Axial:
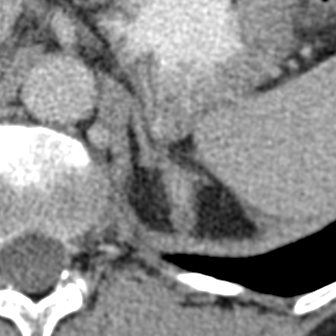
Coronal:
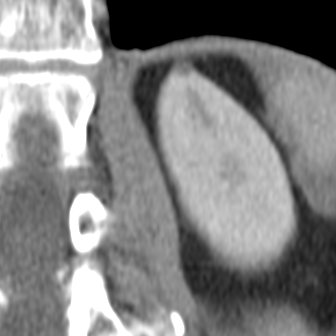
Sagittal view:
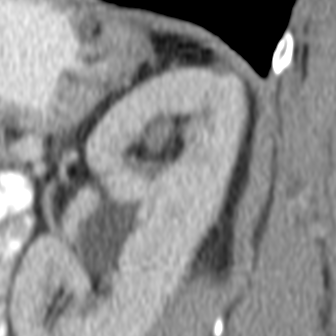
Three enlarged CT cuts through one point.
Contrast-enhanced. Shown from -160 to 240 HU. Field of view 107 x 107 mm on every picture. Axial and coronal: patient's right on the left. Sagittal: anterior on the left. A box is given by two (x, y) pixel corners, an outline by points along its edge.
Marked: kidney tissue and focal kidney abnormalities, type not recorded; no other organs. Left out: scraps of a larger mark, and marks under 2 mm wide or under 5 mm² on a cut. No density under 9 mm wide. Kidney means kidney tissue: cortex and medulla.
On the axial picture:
Left kidney (160, 169)-(196, 214).
| Finding and side | Description | Size on this cut | Attenuation | Position |
|---|---|---|---|---|
| focal abnormality, left kidney | - | 8 x 7 mm | - | (171, 206)-(196, 232) |
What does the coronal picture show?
Left kidney tissue: outline (173, 72) (184, 77) (192, 72) (197, 72) (207, 78) (249, 116) (266, 135) (271, 145) (279, 154) (279, 162) (287, 178) (293, 224) (288, 234) (288, 240) (259, 263) (245, 263) (222, 255) (221, 250) (214, 246) (208, 236) (193, 222) (171, 179) (170, 165) (167, 160) (165, 145) (162, 141) (163, 131) (159, 117) (159, 108) (163, 99) (164, 83).
| Finding and side | Description | Size on this cut | Attenuation | Position |
|---|---|---|---|---|
| focal abnormality, left kidney | upper pole | 6 x 5 mm | - | (171, 59)-(195, 79) |
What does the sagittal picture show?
Left kidney tissue: outline (185, 67) (205, 67) (220, 77) (232, 72) (239, 77) (241, 79) (240, 84) (246, 106) (246, 118) (235, 160) (228, 176) (223, 199) (212, 222) (200, 234) (192, 251) (191, 260) (184, 272) (183, 278) (178, 283) (177, 289) (170, 295) (162, 312) (145, 330) (142, 335) (17, 335) (10, 310) (11, 296) (23, 259) (31, 251) (32, 244) (43, 237) (55, 236) (61, 250) (74, 258) (81, 268) (87, 272) (89, 276) (88, 299) (94, 307) (97, 307) (108, 298) (110, 282) (117, 272) (123, 255) (124, 240) (138, 232) (147, 222) (147, 219) (138, 204) (128, 200) (113, 198) (108, 187) (107, 179) (92, 167) (88, 161) (88, 140) (105, 116) (131, 92) (167, 72) (cut off by the picture's edge).
| Finding and side | Description | Size on this cut | Attenuation | Position |
|---|---|---|---|---|
| focal abnormality, left kidney | upper pole | 6 x 6 mm | - | (208, 58)-(231, 79) |
The focal abnormality at (171, 206)-(196, 232) (axial), (171, 59)-(195, 79) (coronal) and (208, 58)-(231, 79) (sagittal) is one and the same: left kidney, upper pole, 7 x 7 x 5 mm (transverse x AP x craniocaudal).